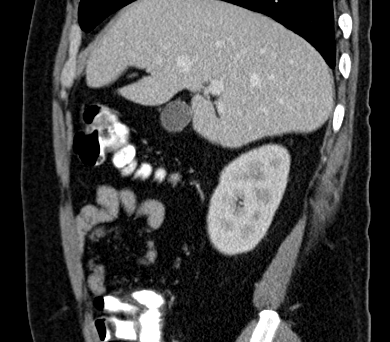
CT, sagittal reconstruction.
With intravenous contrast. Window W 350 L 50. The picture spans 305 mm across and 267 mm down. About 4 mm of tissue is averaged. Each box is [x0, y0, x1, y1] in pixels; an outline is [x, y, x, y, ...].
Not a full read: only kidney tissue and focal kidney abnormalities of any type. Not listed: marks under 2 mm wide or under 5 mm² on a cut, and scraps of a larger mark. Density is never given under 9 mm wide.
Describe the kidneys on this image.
Right kidney [206, 142, 292, 257].
No focal lesion is recorded in the right kidney on this cut.